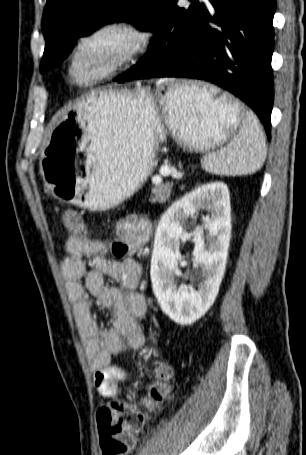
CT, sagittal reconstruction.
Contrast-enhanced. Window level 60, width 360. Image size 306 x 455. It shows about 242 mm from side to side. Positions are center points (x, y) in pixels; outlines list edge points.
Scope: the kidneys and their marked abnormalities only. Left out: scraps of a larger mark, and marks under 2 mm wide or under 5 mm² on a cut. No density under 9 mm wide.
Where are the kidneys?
Left kidney tissue: outline (210, 182) (223, 182) (227, 186) (230, 195) (232, 235) (230, 237) (227, 265) (225, 267) (224, 275) (221, 280) (219, 290) (213, 305) (206, 312) (205, 315) (196, 321) (194, 324) (191, 324) (189, 326) (182, 326) (180, 324) (177, 324) (163, 312) (153, 290) (151, 277) (151, 260) (153, 255) (154, 234) (156, 232) (158, 222) (168, 207) (170, 207) (178, 199) (180, 199) (195, 188) (199, 186) (204, 186).
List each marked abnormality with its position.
None to list on this cut.